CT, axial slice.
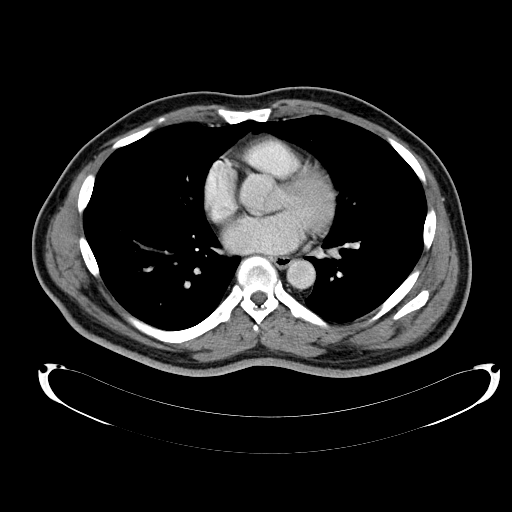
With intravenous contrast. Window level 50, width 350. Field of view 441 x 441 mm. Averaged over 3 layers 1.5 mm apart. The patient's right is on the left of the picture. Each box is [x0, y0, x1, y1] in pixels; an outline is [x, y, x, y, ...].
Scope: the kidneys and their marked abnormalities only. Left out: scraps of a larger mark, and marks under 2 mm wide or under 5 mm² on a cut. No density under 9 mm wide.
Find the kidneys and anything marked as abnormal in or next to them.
This slice is about 10 cm above the level of the kidneys and shows no kidney.